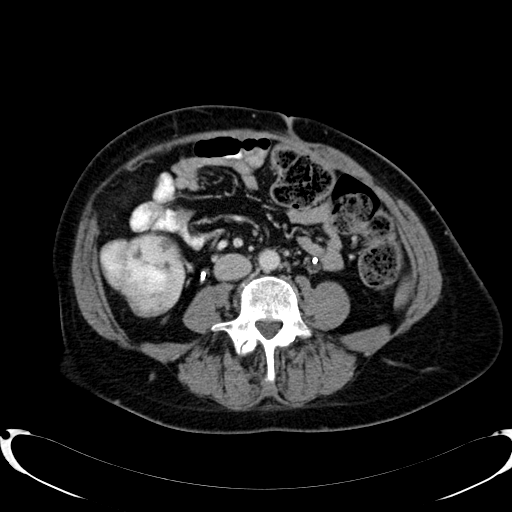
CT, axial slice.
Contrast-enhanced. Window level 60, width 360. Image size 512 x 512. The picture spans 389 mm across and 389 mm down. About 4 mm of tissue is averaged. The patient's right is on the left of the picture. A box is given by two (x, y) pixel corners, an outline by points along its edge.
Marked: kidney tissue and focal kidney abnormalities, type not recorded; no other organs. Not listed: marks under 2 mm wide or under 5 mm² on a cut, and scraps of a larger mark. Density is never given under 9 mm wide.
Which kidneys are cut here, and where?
No kidney is on this slice, which lies less than 3 cm below the level of the kidneys.
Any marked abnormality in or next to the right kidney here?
No.
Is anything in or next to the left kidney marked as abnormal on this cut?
No.